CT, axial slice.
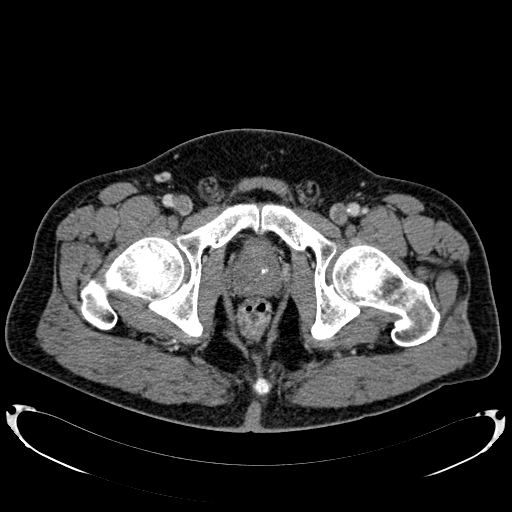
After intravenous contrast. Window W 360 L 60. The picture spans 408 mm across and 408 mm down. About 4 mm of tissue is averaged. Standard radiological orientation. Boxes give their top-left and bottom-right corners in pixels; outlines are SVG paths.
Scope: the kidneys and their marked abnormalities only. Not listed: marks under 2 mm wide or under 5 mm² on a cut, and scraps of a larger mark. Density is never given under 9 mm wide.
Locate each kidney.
No kidney is on this slice, which lies roughly 15 cm below the level of the kidneys.
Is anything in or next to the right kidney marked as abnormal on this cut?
No.
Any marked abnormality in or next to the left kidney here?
No.